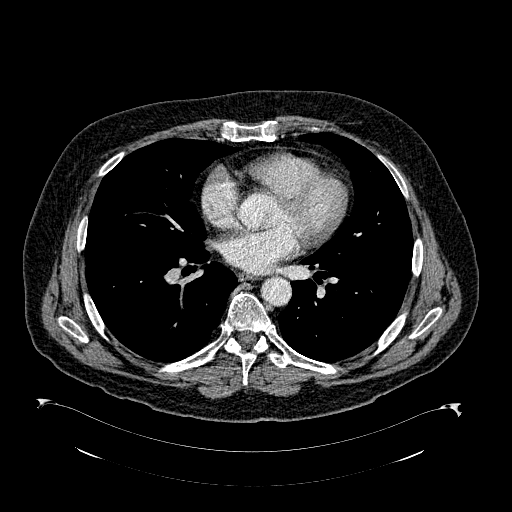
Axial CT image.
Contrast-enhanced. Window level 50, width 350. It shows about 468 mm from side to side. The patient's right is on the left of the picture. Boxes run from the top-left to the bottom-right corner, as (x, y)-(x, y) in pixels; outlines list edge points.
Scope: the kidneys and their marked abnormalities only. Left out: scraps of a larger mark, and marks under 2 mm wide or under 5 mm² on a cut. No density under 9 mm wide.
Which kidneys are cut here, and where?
This slice is about 12 cm above the level of the kidneys and shows no kidney.
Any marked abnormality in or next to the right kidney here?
No.
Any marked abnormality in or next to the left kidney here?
No.